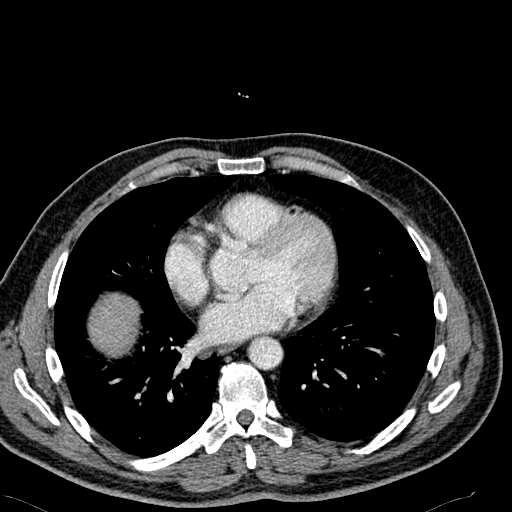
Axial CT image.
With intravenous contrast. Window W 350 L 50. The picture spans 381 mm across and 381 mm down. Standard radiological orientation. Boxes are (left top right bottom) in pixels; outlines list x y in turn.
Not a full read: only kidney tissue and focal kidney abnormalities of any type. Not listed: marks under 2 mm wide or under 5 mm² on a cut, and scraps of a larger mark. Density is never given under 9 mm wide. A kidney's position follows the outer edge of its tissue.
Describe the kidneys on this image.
No kidney is on this slice, which lies roughly 11 cm above the level of the kidneys.